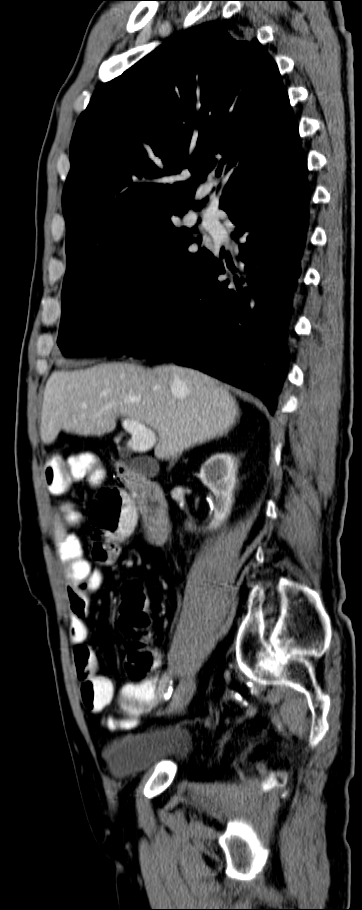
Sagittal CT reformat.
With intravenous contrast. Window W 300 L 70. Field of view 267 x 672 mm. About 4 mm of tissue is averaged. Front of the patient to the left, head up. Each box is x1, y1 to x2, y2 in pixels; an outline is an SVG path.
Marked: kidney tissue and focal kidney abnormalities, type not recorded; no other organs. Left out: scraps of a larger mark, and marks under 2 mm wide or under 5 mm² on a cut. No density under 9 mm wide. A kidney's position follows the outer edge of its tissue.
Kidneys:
Right kidney tissue: outline M216 453H229L236 457L237 472L234 496L228 515L219 526L212 527L211 521L215 512L214 497L212 491L201 481L200 470L205 461Z.
No focal abnormality is recorded in the right kidney on this cut.